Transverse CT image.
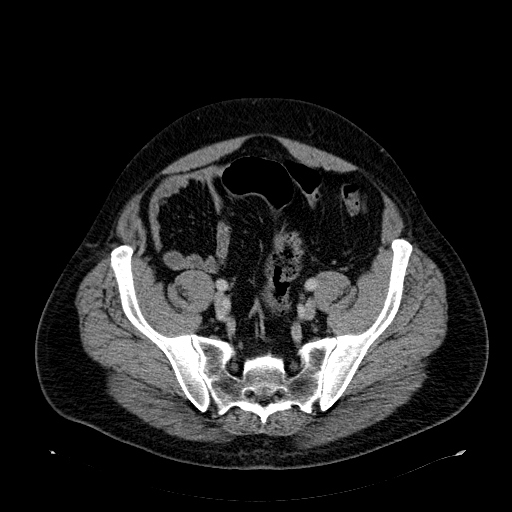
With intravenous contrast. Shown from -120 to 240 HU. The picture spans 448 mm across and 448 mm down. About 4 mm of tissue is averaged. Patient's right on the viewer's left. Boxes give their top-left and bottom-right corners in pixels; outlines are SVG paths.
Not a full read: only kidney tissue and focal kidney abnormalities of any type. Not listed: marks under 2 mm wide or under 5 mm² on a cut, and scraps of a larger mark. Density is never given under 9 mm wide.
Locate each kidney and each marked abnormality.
This slice is about 12 cm below the level of the kidneys and shows no kidney.